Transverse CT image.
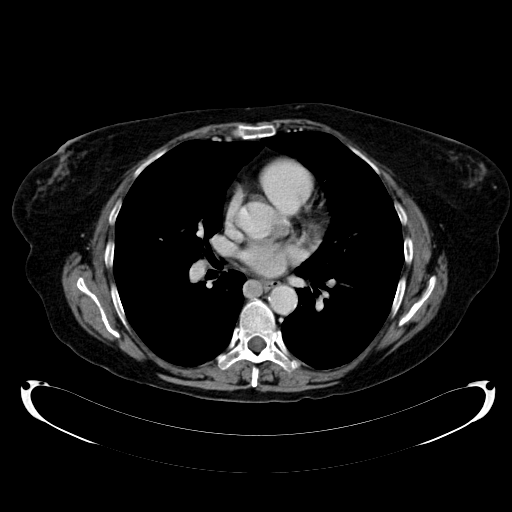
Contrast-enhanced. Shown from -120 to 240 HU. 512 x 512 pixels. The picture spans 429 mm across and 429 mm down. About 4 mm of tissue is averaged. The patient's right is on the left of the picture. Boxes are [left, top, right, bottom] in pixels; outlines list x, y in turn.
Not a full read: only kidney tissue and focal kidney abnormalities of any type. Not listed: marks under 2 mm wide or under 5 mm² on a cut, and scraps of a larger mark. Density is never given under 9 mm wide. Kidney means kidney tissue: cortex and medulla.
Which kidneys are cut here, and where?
This slice is roughly 12 cm above the level of the kidney and shows no kidney.
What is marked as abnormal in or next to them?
None.